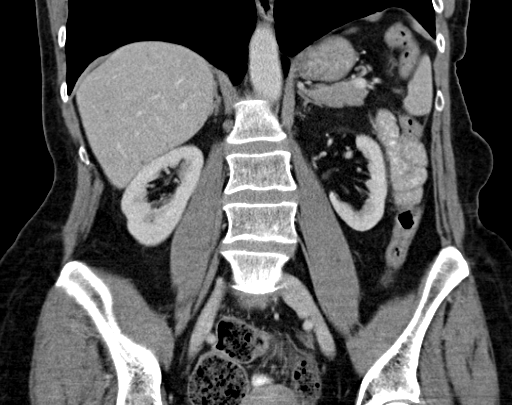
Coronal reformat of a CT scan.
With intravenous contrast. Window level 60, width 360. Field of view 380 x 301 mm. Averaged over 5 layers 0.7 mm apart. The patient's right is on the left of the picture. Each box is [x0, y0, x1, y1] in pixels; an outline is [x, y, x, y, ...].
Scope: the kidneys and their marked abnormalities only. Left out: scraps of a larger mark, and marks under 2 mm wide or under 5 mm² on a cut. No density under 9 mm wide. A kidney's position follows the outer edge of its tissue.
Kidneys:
Right kidney [119, 144, 205, 248]. Left kidney tissue: [328, 133, 389, 234].
No focal abnormality is recorded in either kidney on this cut.